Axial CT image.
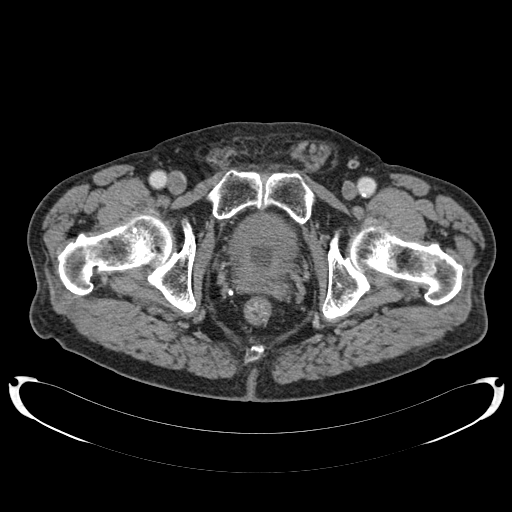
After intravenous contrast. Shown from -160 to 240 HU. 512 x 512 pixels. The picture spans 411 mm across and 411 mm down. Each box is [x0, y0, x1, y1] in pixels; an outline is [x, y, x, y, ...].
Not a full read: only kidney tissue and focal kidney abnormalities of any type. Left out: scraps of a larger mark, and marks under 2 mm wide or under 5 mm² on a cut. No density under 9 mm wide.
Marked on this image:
This slice is about 17 cm below the level of the kidneys and shows no kidney.